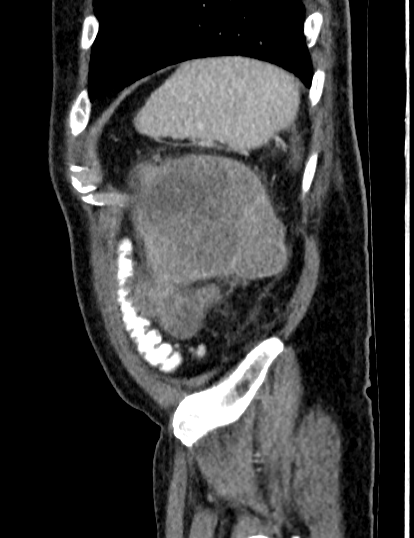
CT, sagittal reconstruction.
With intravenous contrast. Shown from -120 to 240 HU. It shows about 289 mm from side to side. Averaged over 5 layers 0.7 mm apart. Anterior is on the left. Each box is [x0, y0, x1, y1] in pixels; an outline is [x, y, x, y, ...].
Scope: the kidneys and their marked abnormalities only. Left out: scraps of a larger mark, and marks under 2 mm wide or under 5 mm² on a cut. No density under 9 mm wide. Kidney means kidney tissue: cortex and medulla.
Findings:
Left kidney tissue: outline [208, 278, 224, 279, 225, 281, 220, 283, 210, 283, 203, 289, 188, 289, 184, 286, 195, 283, 199, 280].
[{"finding": "focal abnormality", "kidney": "left", "size": "131 x 115 mm", "density": "mean about 55 HU", "location": "outline [196, 154, 217, 155, 234, 159, 249, 167, 263, 179, 265, 189, 269, 196, 269, 200, 276, 212, 276, 215, 280, 218, 284, 226, 287, 259, 281, 270, 274, 276, 260, 277, 254, 279, 205, 279, 196, 284, 189, 285, 187, 286, 193, 289, 207, 289, 209, 287, 217, 293, 219, 300, 207, 309, 202, 323, 196, 332, 196, 335, 185, 339, 177, 339, 170, 335, 167, 329, 159, 323, 160, 319, 157, 316, 142, 316, 141, 313, 144, 311, 144, 310, 140, 307, 134, 306, 134, 303, 137, 300, 134, 293, 137, 290, 128, 282, 128, 279, 136, 273, 136, 269, 141, 265, 144, 253, 142, 239, 132, 226, 137, 200, 137, 187, 140, 171, 161, 160]"}]